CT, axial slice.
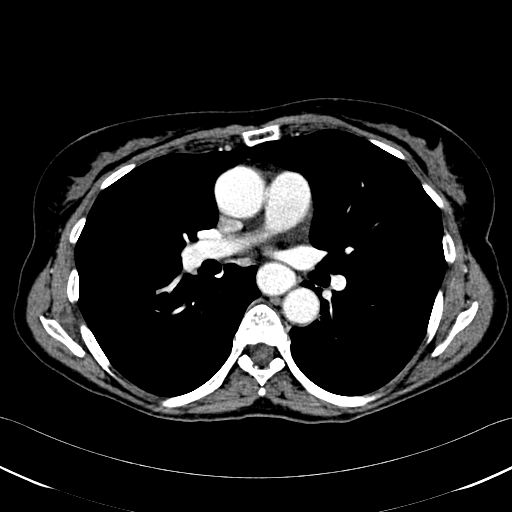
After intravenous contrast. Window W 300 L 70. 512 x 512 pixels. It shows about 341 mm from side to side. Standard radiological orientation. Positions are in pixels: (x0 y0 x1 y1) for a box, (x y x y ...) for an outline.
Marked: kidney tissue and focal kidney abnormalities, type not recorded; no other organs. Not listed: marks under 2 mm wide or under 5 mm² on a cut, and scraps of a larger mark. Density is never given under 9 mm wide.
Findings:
The slice lies above the level of the kidneys, by about 11 cm; no kidney tissue is cut.